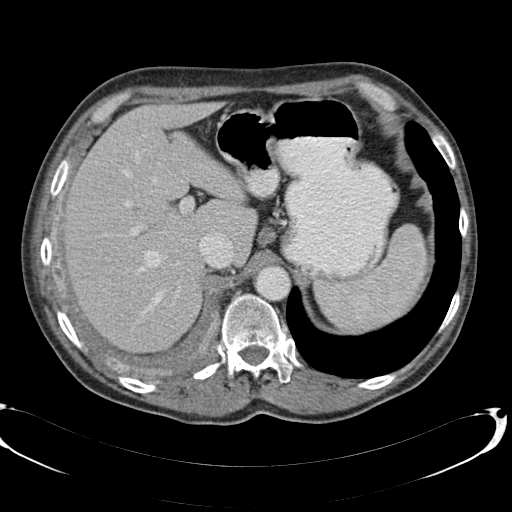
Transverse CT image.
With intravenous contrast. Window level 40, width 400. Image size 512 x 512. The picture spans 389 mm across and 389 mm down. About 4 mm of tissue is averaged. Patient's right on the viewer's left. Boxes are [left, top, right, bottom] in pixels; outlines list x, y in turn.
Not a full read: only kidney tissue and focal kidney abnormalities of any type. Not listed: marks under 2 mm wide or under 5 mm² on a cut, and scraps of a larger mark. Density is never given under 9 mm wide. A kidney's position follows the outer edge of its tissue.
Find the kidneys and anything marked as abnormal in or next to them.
This slice is less than 3 cm above the level of the kidney and shows no kidney.